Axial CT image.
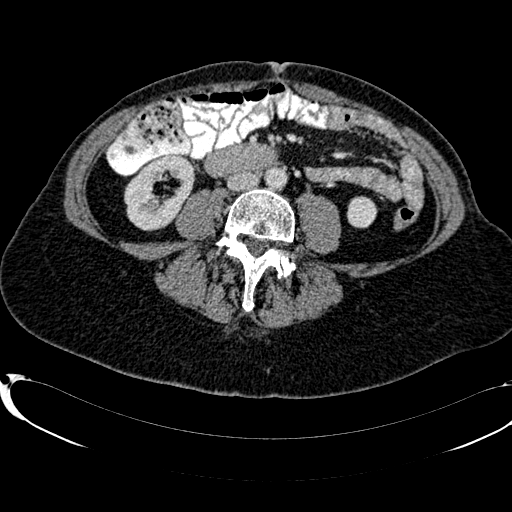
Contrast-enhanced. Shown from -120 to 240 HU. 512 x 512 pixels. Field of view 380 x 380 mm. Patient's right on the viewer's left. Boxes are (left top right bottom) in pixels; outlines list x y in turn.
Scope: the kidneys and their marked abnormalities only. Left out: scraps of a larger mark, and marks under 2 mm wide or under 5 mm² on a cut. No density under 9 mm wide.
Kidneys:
Right kidney (123 155 196 231). Left kidney tissue: (346 195 378 230), cut through its lower third.
No lesion is recorded in either kidney on this cut.